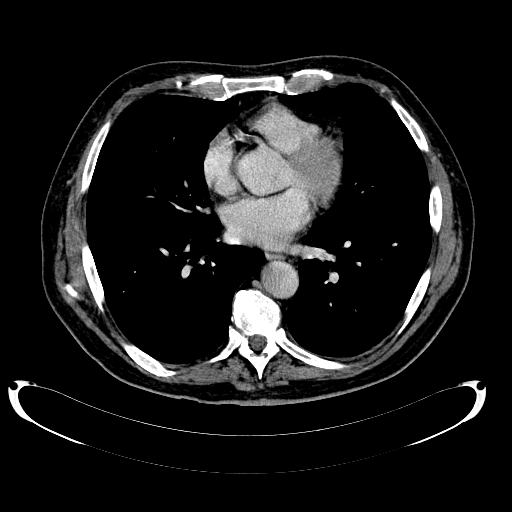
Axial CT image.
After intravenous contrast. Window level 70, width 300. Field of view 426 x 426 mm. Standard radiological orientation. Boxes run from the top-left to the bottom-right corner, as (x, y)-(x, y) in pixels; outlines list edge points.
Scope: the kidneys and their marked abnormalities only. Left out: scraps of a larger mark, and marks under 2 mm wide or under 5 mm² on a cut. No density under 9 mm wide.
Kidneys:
This slice is roughly 10 cm above the level of the kidneys and shows no kidney.